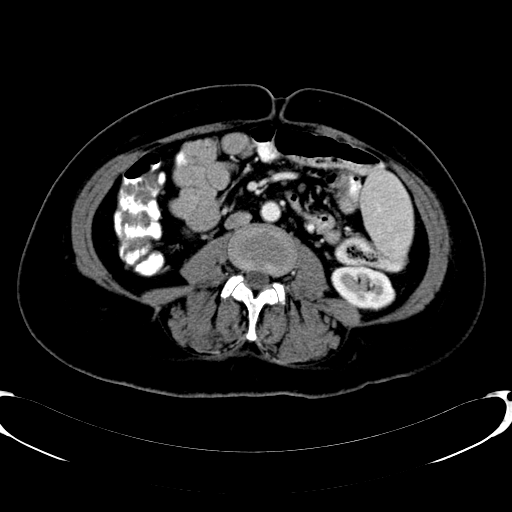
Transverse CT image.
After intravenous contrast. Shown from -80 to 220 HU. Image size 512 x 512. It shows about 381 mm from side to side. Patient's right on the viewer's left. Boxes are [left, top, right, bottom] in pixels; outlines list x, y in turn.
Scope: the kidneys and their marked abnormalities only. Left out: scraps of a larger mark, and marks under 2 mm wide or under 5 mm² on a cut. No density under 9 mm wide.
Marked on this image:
The right kidney is not seen on this cut. Left kidney tissue: outline [344, 267, 364, 267, 382, 273, 388, 278, 391, 283, 392, 288, 394, 290, 394, 300, 390, 304, 379, 309, 362, 309, 351, 304, 342, 298, 331, 282, 331, 276, 336, 269], at the level of its lower third.
No lesion is recorded in the left kidney on this cut.